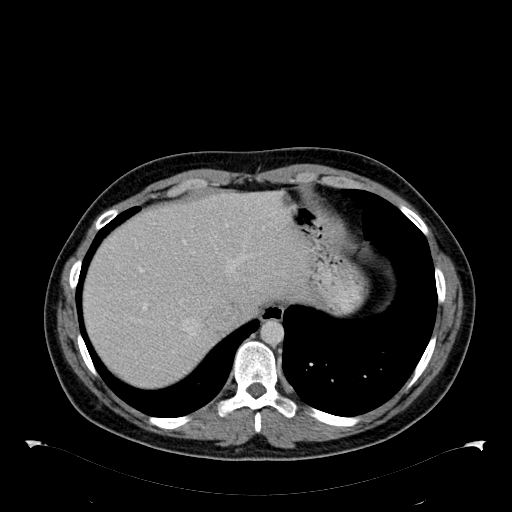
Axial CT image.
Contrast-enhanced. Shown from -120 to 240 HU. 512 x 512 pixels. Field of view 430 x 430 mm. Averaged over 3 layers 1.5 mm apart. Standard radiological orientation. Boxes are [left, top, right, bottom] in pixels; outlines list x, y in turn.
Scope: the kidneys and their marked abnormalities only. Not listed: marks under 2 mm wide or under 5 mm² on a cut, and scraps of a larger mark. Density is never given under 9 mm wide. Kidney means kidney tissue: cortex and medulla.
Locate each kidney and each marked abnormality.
This slice is roughly 5 cm above the level of the kidneys and shows no kidney.